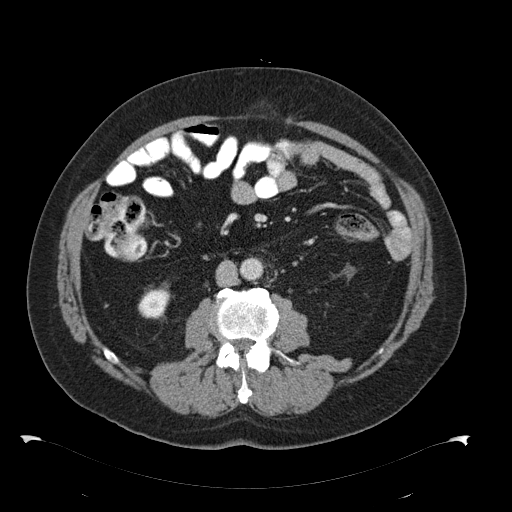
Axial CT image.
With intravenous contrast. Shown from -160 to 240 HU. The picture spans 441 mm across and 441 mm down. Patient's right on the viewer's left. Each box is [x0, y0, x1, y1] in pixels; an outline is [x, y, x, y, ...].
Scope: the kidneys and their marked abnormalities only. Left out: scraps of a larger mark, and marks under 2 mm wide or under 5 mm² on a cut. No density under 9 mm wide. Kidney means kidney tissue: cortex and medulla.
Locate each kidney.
The right renal parenchyma is at [137, 288, 172, 320], cut through its lower third. The left kidney is not seen on this cut.
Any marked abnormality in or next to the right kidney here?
No. No abnormality is recorded in the right kidney on this cut.
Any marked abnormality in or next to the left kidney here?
No.